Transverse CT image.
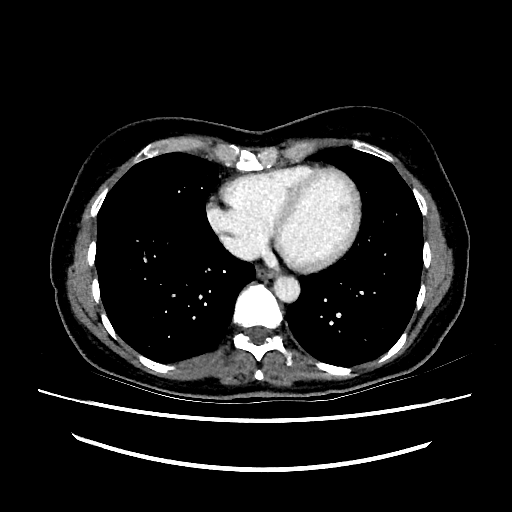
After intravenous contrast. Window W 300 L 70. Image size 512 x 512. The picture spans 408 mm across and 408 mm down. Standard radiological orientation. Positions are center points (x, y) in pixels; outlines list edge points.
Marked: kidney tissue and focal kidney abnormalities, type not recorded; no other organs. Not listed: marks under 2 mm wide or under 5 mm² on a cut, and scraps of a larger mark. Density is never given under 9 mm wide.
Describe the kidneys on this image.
No kidney is on this slice, which lies roughly 7 cm above the level of the kidneys.